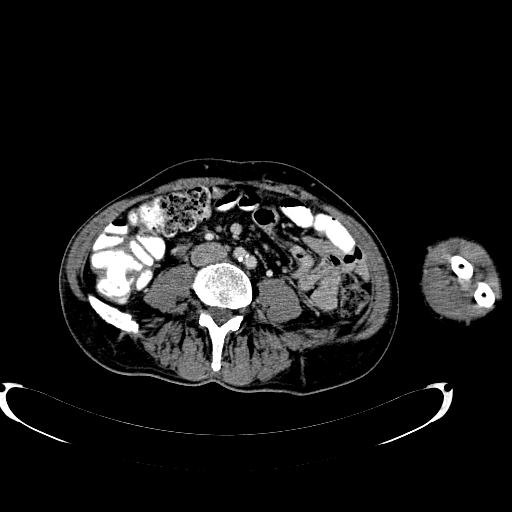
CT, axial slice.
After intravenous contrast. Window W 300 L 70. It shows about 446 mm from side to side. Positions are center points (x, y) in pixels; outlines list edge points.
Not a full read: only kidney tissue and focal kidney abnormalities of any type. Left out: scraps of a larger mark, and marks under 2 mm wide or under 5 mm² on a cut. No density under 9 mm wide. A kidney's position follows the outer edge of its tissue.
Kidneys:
The slice lies below the level of the kidneys, by less than 3 cm; no kidney tissue is cut.